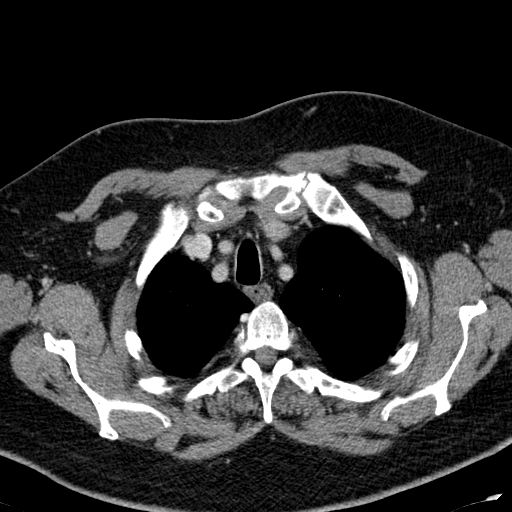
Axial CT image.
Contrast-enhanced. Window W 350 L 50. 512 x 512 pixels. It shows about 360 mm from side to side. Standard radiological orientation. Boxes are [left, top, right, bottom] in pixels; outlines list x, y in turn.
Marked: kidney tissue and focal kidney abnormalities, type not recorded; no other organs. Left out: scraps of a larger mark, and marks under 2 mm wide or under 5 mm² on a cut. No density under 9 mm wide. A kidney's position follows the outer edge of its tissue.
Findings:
This slice is about 23 cm above the level of the kidneys and shows no kidney.